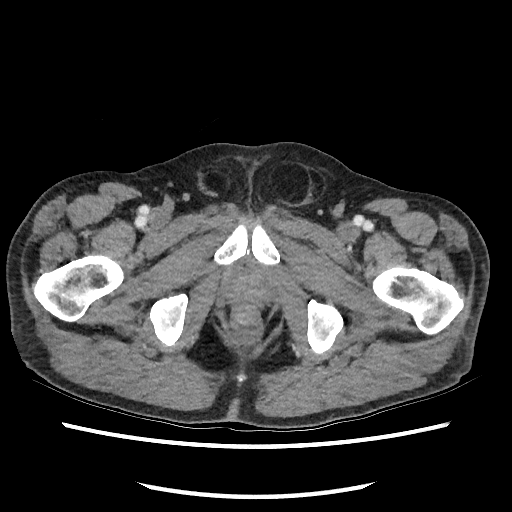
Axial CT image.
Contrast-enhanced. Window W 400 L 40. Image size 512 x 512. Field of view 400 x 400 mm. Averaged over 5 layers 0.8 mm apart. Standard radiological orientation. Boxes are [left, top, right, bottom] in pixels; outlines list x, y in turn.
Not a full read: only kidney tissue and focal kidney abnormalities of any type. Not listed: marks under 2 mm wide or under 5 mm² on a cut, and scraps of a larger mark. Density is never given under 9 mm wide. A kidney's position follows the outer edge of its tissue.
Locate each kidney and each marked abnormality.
The slice lies below the level of the kidneys, by roughly 22 cm; no kidney tissue is cut.